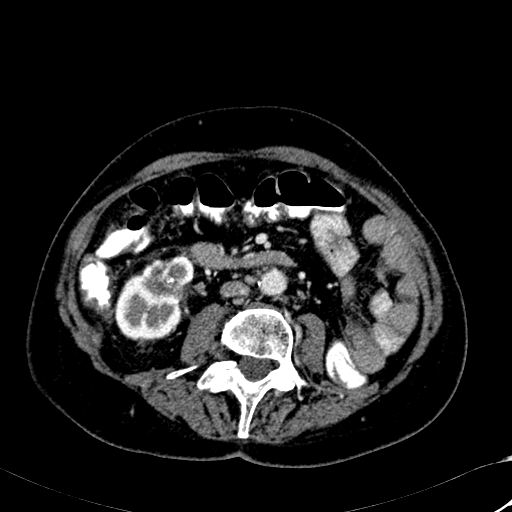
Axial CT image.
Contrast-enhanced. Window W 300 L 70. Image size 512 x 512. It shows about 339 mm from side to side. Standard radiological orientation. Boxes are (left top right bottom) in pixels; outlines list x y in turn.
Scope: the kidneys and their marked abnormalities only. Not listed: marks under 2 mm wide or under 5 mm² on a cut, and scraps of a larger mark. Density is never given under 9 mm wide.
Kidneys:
Right kidney (115 255 195 342), at the level of its lower pole. The left kidney is not seen on this cut.
The right kidney shows no marked focal abnormality here.